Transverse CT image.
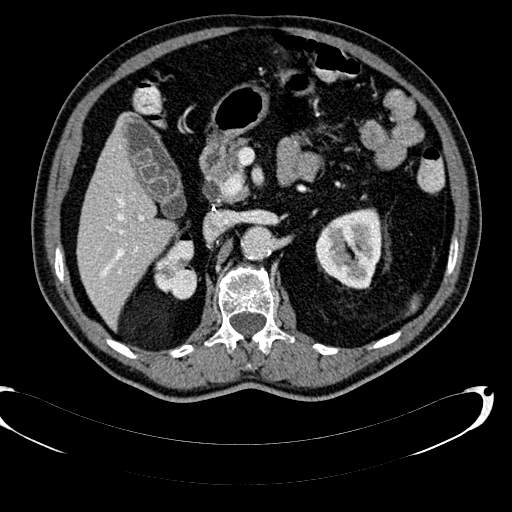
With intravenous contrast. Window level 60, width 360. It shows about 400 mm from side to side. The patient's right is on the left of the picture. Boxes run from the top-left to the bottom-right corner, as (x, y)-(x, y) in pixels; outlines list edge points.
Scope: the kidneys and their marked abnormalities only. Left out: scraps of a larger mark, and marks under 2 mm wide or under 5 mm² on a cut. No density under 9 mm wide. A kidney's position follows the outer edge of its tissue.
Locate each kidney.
The right kidney is not seen on this cut. Left kidney tissue: (314, 207)-(383, 290), cut through its upper pole.
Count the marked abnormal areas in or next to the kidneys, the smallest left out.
None to list on this cut.